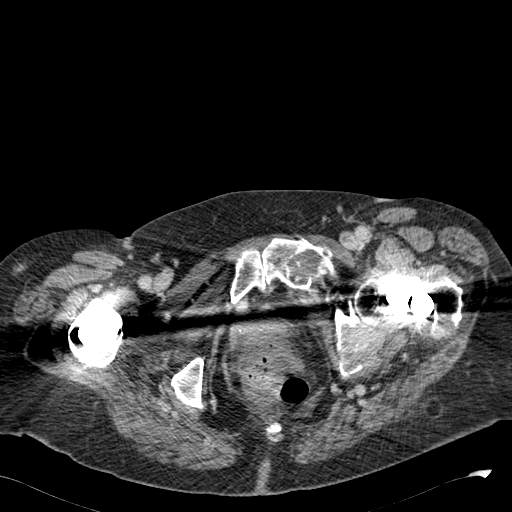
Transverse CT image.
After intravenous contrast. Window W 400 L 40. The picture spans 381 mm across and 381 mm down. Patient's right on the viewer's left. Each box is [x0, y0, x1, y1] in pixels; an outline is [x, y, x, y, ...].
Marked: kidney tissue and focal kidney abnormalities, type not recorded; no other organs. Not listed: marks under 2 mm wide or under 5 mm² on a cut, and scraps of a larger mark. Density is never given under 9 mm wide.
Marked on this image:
The slice lies below the level of the kidneys, by about 16 cm; no kidney tissue is cut.